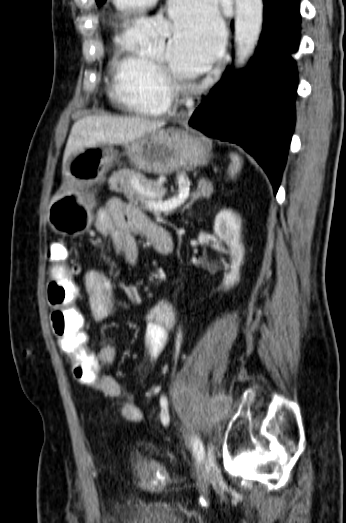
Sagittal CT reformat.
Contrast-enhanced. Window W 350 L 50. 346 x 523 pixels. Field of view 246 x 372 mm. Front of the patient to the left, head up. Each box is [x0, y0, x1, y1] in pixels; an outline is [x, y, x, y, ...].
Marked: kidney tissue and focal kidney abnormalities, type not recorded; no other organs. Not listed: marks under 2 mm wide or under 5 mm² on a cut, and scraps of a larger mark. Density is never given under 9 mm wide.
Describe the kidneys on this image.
Left kidney tissue: [212, 209, 246, 289].
The left kidney shows no marked lesion here.